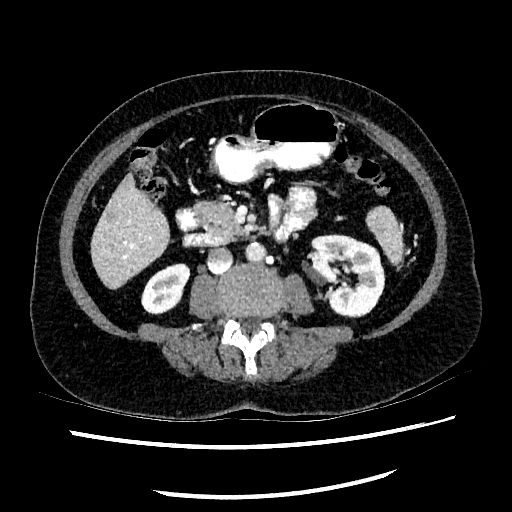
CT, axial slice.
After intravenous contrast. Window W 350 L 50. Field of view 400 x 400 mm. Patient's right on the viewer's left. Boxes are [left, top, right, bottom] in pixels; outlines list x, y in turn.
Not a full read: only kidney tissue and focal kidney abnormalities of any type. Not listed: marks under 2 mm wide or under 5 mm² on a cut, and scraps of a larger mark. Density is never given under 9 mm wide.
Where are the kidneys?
Right kidney tissue: outline [178, 264, 187, 266, 189, 268, 190, 274, 188, 282, 183, 286, 181, 297, 175, 305, 169, 310, 162, 313, 150, 313, 144, 307, 143, 304, 143, 290, 144, 292, 146, 286, 159, 272]; the slice crosses its lower third. Left kidney tissue: outline [327, 236, 345, 236, 359, 241, 369, 247, 374, 248, 379, 255, 381, 267, 384, 269, 384, 289, 371, 310, 363, 315, 339, 314, 331, 306, 332, 294, 352, 287, 357, 282, 358, 276, 351, 271, 351, 265, 347, 261, 342, 260, 338, 256, 320, 255, 313, 248, 312, 244, 316, 239], at the level of its middle third.
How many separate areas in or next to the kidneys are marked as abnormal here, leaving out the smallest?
None.
No focal abnormality is marked in either kidney on this image.